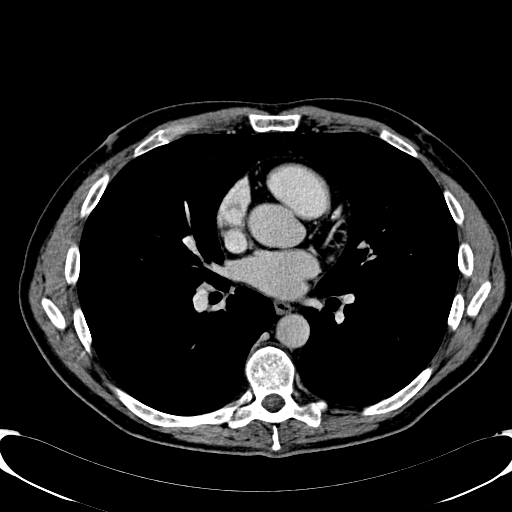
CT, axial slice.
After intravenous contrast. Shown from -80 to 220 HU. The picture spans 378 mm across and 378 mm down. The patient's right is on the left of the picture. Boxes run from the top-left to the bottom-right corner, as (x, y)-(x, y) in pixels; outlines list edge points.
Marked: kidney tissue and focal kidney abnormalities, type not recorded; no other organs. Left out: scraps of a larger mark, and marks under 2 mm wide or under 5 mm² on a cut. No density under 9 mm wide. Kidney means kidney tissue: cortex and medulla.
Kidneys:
No kidney is on this slice, which lies about 14 cm above the level of the kidney.